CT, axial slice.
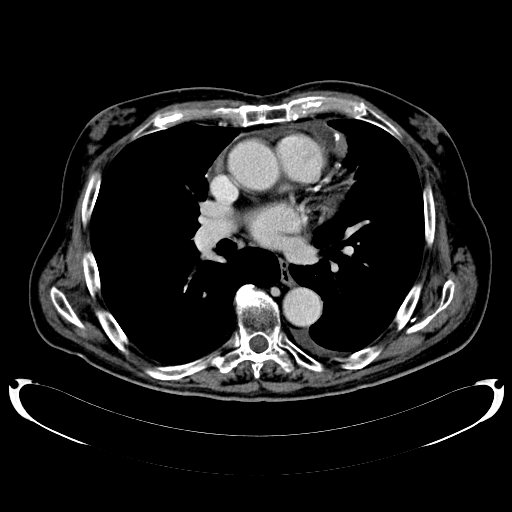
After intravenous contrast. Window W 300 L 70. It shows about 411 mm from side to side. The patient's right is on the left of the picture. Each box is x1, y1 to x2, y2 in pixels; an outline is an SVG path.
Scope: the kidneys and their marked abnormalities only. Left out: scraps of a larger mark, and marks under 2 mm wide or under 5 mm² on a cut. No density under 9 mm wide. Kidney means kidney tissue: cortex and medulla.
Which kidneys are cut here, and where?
No kidney is on this slice, which lies about 13 cm above the level of the kidneys.
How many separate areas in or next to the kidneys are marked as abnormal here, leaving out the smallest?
None.